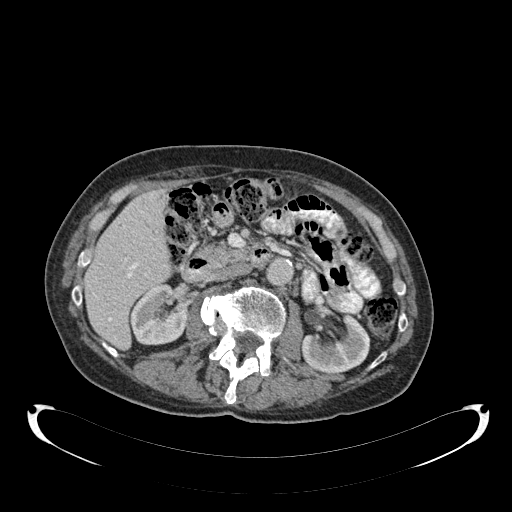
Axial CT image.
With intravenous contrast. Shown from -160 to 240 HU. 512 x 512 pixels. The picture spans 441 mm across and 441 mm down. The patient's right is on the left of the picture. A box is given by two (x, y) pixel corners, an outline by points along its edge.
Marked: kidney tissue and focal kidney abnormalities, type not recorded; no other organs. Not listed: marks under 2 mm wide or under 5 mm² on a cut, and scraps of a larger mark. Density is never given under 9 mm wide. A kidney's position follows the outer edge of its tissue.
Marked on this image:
Right kidney tissue: outline (156, 285) (166, 285) (171, 288) (171, 295) (167, 301) (166, 306) (159, 314) (159, 316) (161, 318) (167, 319) (175, 312) (182, 311) (187, 311) (189, 316) (187, 319) (186, 327) (182, 335) (177, 340) (164, 345) (143, 345) (137, 340) (135, 333) (133, 332) (132, 312) (141, 297) (148, 290). Left kidney tissue: outline (346, 316) (351, 316) (358, 320) (369, 336) (370, 346) (367, 358) (359, 366) (340, 374) (318, 372) (317, 370) (309, 367) (304, 360) (302, 352) (302, 344) (304, 338) (307, 336) (318, 337) (320, 343) (324, 346) (333, 344) (334, 342) (343, 342) (347, 335) (346, 325) (344, 322) (344, 317), cut through its middle third.
No lesion is recorded in either kidney on this cut.